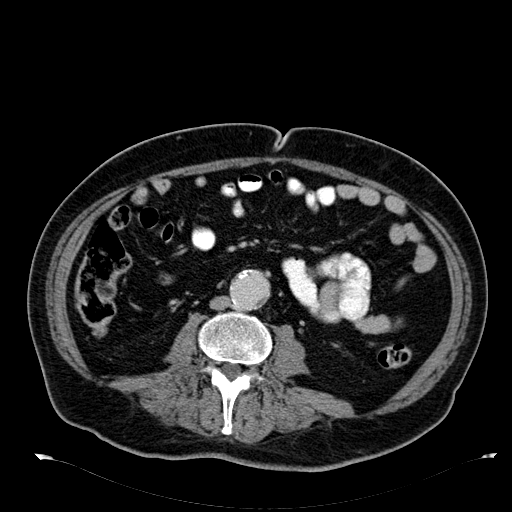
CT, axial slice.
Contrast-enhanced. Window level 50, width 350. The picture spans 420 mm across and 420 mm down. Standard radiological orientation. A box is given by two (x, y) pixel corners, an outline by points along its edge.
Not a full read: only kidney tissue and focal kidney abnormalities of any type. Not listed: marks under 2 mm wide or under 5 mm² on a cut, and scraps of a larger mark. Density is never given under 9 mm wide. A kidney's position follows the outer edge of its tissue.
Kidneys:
No kidney is on this slice, which lies less than 3 cm below the level of the kidneys.